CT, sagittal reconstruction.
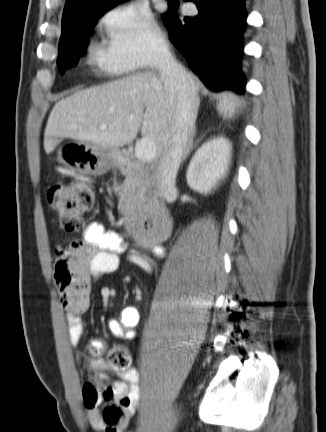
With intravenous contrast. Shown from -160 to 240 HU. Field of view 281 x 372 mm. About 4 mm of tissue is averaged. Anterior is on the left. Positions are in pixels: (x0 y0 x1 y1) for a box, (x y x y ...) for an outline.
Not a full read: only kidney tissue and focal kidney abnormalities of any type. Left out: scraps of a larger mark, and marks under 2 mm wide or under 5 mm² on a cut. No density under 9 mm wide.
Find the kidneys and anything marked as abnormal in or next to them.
Right kidney tissue: outline (220 137 228 140 230 144 228 172 214 190 208 193 201 193 191 188 188 184 187 173 190 163 195 153 205 143 213 139 218 139).
The right kidney shows no marked focal abnormality here.